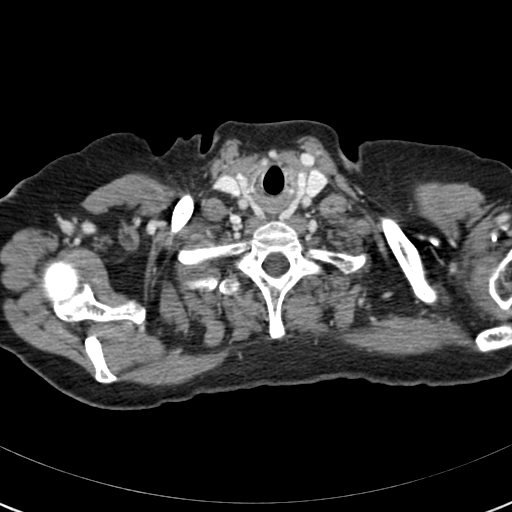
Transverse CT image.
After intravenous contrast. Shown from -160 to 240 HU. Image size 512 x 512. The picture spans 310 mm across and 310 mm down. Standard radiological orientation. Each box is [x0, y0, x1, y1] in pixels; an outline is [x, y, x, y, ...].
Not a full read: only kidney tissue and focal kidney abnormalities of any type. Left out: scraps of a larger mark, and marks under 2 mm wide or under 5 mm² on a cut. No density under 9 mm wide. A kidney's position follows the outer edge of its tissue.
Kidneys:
No kidney is on this slice, which lies roughly 25 cm above the level of the kidneys.